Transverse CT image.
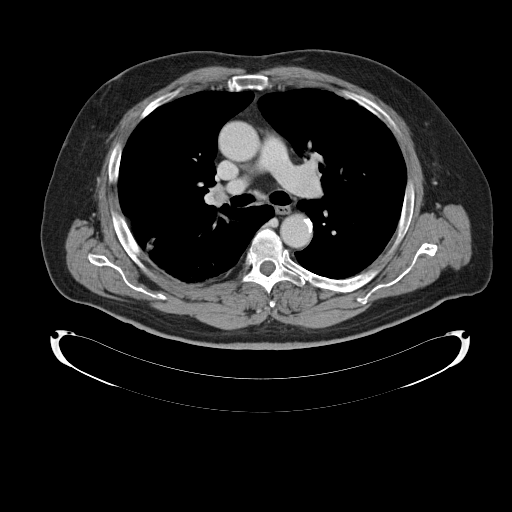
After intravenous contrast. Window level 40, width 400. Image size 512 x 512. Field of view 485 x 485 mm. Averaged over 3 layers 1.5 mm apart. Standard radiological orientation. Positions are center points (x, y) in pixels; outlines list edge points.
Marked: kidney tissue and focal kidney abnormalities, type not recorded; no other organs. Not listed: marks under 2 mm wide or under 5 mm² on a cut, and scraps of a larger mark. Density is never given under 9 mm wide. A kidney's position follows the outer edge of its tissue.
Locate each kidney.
This slice is roughly 16 cm above the level of the kidneys and shows no kidney.
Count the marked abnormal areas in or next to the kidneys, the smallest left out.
None.